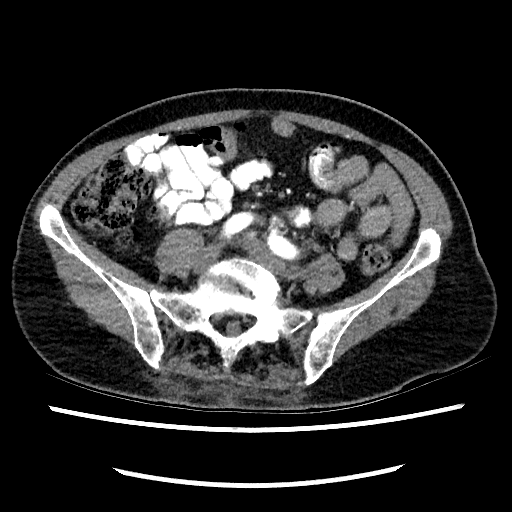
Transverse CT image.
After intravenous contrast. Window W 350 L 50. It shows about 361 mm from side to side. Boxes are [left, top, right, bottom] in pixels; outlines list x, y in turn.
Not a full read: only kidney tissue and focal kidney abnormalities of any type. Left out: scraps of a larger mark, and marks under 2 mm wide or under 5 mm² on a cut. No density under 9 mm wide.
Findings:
The slice lies below the level of the kidneys, by less than 3 cm; no kidney tissue is cut.